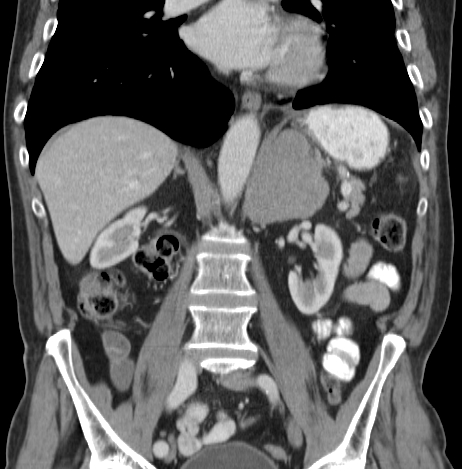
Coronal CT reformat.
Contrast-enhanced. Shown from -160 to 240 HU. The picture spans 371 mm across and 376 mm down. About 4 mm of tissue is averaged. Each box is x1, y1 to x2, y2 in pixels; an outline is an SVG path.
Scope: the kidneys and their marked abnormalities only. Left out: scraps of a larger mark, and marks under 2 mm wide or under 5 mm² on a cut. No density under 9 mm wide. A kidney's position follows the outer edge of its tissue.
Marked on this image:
Right kidney tissue: x1=88 y1=207 x2=148 y2=271. Left kidney tissue: x1=286 y1=222 x2=345 y2=316.
No focal abnormality is marked in either kidney on this image.